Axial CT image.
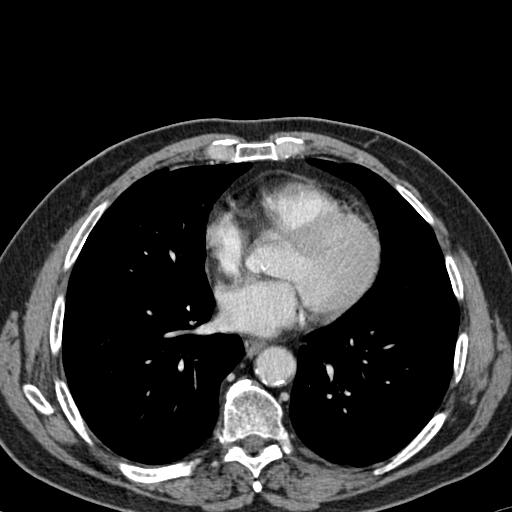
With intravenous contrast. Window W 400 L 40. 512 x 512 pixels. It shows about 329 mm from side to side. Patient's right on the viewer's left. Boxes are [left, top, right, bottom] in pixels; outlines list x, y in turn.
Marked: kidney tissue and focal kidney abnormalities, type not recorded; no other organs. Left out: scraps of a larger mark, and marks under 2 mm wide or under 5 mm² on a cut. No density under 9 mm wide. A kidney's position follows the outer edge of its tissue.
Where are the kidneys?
No kidney is on this slice, which lies about 9 cm above the level of the kidneys.
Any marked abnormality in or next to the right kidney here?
No.
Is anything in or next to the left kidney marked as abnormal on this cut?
No.